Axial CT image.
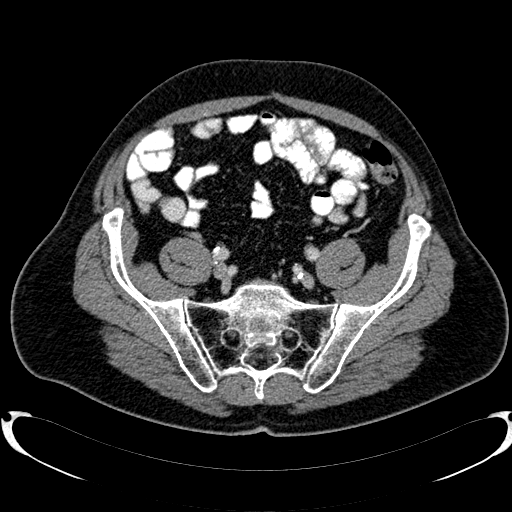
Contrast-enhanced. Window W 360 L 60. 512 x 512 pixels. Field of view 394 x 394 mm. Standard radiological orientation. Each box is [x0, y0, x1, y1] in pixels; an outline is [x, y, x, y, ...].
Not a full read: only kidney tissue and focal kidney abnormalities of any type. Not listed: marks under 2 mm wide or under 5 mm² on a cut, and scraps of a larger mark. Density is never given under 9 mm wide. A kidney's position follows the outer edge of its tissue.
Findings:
This slice is roughly 9 cm below the level of the kidneys and shows no kidney.